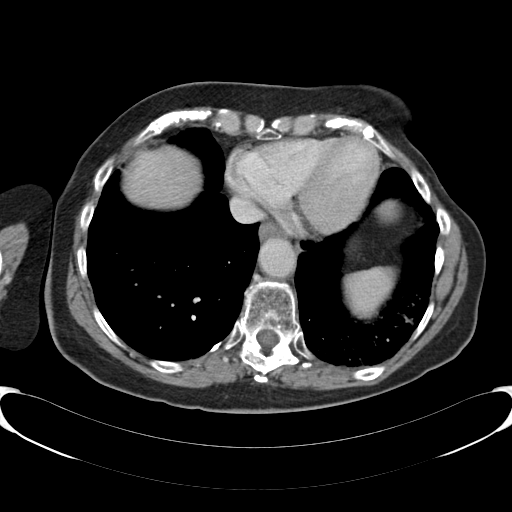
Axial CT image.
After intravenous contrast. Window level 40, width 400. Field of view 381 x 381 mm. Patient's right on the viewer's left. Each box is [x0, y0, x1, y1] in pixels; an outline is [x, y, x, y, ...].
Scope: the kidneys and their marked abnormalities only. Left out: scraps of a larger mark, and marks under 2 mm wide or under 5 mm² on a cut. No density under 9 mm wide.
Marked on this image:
The slice lies above the level of the kidneys, by less than 3 cm; no kidney tissue is cut.